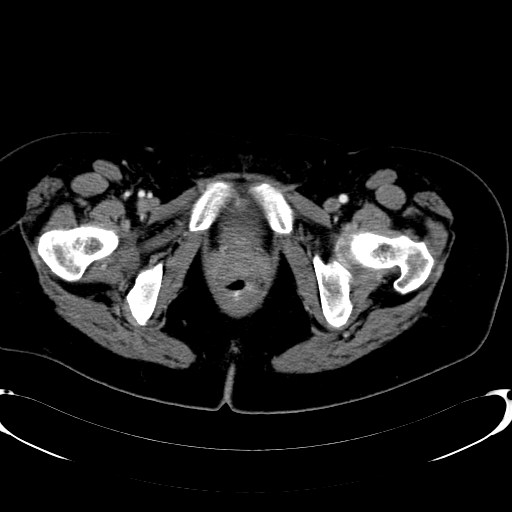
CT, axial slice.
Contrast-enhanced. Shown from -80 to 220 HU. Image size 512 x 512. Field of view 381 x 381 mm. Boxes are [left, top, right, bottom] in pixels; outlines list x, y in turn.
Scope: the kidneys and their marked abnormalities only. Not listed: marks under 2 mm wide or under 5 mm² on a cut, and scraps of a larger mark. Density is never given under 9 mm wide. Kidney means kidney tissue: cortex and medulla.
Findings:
This slice is roughly 18 cm below the level of the kidneys and shows no kidney.